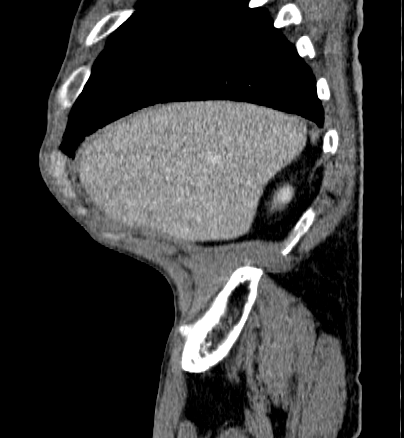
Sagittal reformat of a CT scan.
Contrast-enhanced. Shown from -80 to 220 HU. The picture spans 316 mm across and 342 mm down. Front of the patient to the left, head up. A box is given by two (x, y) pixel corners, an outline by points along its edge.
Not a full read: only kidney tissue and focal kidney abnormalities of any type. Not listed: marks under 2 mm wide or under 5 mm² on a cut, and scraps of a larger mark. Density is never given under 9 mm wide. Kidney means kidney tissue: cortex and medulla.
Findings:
Right kidney (271, 184)-(296, 209).
No focal abnormality is recorded in the right kidney on this cut.